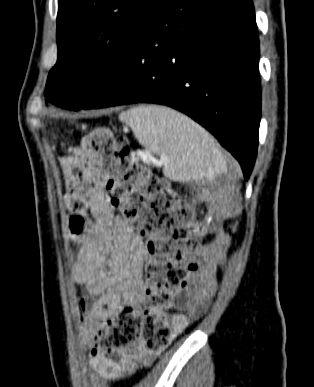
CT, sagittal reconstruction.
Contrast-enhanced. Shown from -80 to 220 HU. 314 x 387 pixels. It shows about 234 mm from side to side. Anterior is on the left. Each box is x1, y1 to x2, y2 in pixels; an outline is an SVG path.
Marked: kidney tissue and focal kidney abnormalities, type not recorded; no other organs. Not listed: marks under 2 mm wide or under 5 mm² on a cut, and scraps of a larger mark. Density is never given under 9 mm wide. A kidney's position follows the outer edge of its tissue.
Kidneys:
No left kidney tissue is outlined on this cut, only the focal lesion.
The left kidney has a focal lesion of 3.9 x 2.2 cm, outline M218 236H231L229 245L225 247V249L227 250L226 252L227 254L226 263L227 264L224 267L223 266H205L203 264H189L187 262H184V260H186L188 258H192L194 256H202L204 254H210L213 250H216L217 249L216 240L218 239Z; average density 65 HU. 5.6 x 2.7 cm focal lesion of the left kidney, outline M227 155L231 161H230L232 163H235L239 168L238 170L240 172L241 179L239 183L241 187L237 189L242 195L239 196L242 198V213L238 218H234L232 220H224L221 227L222 230H215L209 226L212 225V219L208 214V209L206 204L210 198L214 196L212 193L208 190L215 188L209 187L218 182L215 180L216 177L223 176L222 174L224 172L220 171L226 168L224 165L225 161L223 158Z; mean about 65 HU.
Summary: two separate marked areas; the largest, on the left, measures 5.6 x 2.7 cm.